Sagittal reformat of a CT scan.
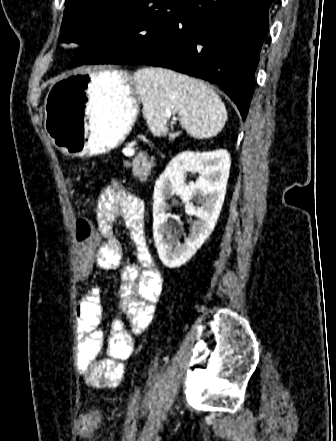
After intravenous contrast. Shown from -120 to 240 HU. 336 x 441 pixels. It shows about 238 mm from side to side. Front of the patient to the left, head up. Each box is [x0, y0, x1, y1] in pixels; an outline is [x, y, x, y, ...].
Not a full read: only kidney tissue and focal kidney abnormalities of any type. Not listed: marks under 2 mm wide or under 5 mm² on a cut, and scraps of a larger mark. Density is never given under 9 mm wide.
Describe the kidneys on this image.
Left kidney tissue: outline [218, 150, 224, 150, 231, 155, 231, 165, 224, 201, 217, 220, 204, 243, 188, 261, 180, 267, 168, 267, 163, 263, 158, 253, 153, 231, 153, 202, 155, 186, 157, 181, 161, 178, 166, 167, 172, 162, 175, 156, 183, 153, 206, 153].